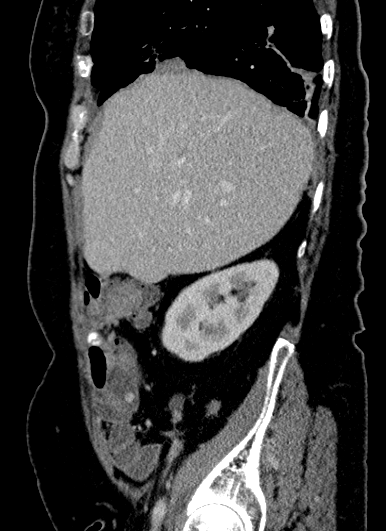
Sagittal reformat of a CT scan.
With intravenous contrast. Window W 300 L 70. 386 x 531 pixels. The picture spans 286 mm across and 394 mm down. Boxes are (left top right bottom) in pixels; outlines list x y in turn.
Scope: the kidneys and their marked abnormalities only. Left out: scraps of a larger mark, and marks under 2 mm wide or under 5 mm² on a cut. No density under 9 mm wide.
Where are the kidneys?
Right kidney (161 258 281 364).
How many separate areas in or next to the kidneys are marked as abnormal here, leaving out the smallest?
None.
No lesion is recorded in the right kidney on this cut.